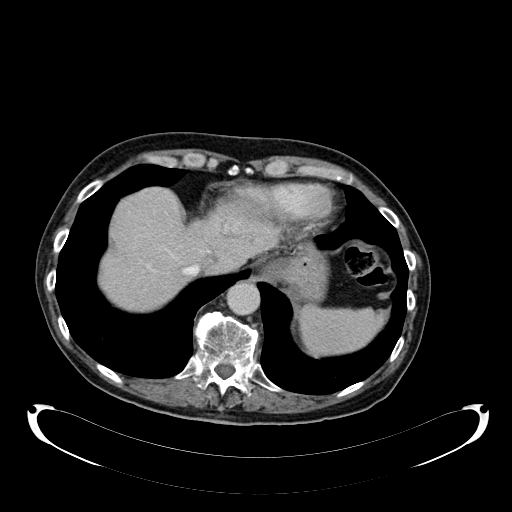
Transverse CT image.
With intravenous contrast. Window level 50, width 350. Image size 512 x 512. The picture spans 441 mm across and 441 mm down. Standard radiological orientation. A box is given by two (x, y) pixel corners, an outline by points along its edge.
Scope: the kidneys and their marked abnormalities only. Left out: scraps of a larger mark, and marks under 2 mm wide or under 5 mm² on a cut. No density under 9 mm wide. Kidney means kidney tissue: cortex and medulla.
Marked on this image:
The slice lies above the level of the kidneys, by less than 3 cm; no kidney tissue is cut.